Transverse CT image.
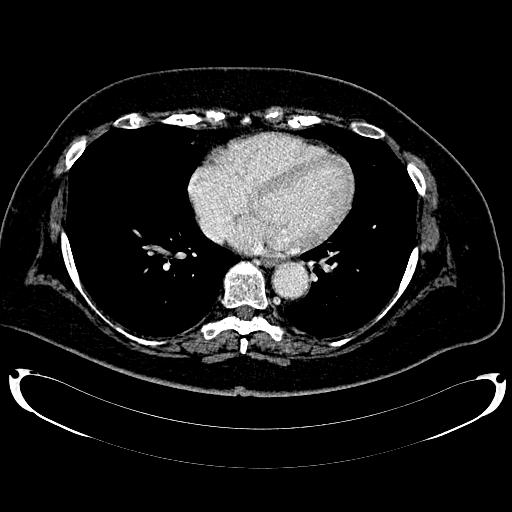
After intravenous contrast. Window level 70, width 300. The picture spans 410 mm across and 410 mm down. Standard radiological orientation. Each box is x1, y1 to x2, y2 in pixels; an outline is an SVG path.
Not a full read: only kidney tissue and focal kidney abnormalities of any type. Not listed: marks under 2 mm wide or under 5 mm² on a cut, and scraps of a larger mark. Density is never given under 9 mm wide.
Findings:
The slice lies above the level of the kidney, by about 14 cm; no kidney tissue is cut.